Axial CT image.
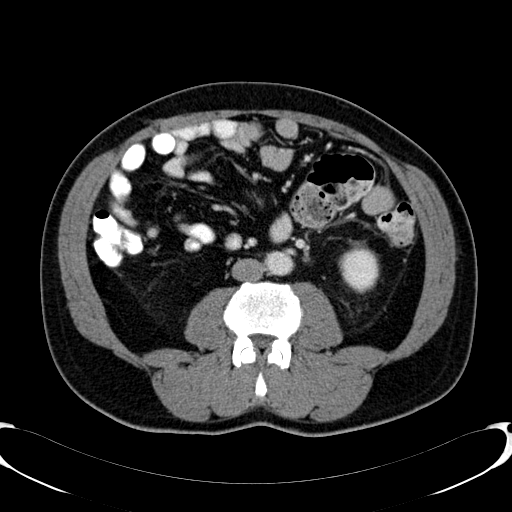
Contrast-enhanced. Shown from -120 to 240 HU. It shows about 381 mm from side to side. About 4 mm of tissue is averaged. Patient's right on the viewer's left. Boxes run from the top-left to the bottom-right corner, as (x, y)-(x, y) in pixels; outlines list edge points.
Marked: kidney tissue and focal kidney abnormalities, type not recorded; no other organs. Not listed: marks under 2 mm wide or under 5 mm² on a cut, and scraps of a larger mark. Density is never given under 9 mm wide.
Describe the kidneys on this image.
This cut lies at the very end of the right kidney. The left renal parenchyma is at (339, 249)-(381, 292); the slice crosses its lower pole.
No focal abnormality is marked in the left kidney on this image.